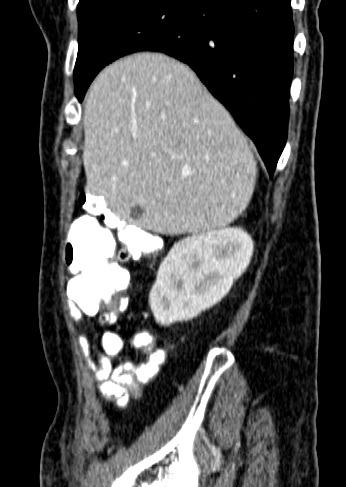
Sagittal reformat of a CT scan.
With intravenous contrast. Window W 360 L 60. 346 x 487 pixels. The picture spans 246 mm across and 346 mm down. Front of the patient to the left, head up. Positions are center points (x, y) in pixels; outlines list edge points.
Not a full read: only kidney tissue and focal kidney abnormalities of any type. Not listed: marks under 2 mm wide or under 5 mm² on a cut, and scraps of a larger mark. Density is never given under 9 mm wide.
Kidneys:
Right kidney tissue: outline (232, 228) (245, 230) (252, 237) (253, 241) (254, 251) (252, 259) (248, 263) (241, 276) (233, 282) (232, 287) (215, 304) (210, 308) (200, 312) (194, 318) (189, 319) (187, 321) (160, 323) (155, 318) (151, 308) (151, 291) (156, 276) (172, 247) (182, 241) (187, 236) (196, 236) (198, 234) (210, 234) (212, 232) (218, 232) (220, 230) (230, 230).
No focal abnormality is recorded in the right kidney on this cut.